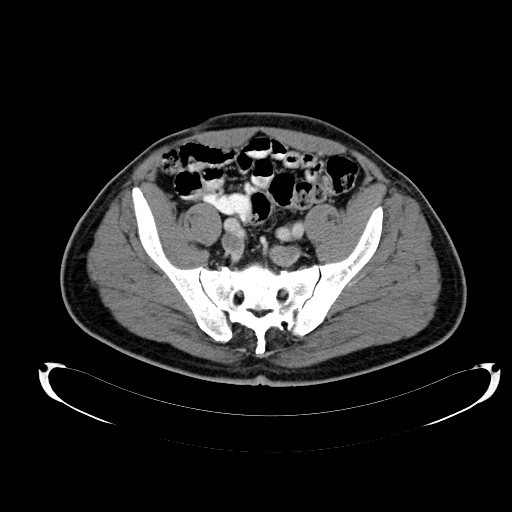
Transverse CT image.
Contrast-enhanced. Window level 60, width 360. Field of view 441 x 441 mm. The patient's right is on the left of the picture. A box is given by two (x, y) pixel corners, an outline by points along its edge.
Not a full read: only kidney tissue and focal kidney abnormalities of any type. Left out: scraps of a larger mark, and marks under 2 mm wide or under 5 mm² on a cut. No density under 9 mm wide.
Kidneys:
The slice lies below the level of the kidneys, by about 9 cm; no kidney tissue is cut.